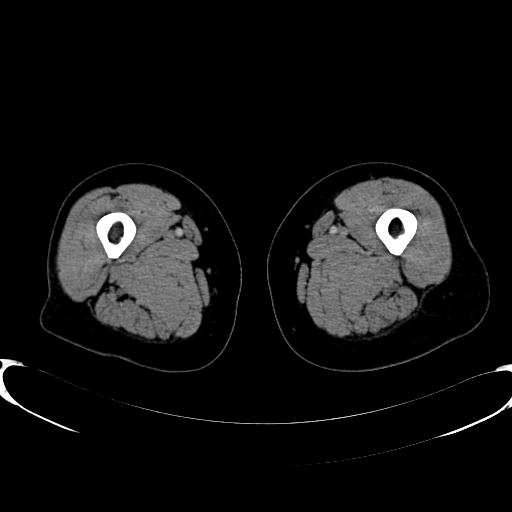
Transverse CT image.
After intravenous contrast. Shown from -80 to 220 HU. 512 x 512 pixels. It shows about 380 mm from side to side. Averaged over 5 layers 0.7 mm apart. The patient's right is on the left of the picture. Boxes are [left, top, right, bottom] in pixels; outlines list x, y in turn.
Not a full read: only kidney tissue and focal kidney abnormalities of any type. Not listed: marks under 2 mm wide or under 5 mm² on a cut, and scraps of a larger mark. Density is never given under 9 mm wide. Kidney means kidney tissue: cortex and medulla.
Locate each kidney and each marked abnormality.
The slice lies below the level of the kidneys, by about 31 cm; no kidney tissue is cut.